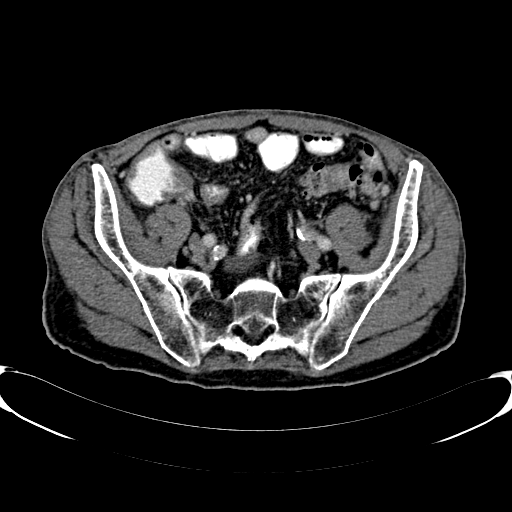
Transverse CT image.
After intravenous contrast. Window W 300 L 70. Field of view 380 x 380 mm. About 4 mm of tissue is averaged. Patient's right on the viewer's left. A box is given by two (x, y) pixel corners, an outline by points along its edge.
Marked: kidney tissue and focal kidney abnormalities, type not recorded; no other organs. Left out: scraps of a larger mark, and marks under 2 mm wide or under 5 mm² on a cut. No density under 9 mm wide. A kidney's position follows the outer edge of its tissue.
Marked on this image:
No kidney is on this slice, which lies about 12 cm below the level of the kidneys.